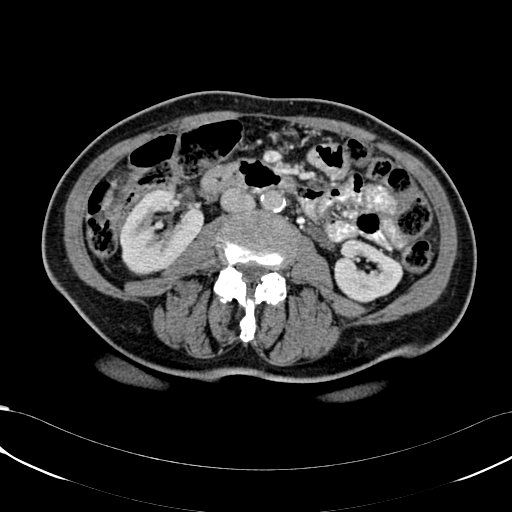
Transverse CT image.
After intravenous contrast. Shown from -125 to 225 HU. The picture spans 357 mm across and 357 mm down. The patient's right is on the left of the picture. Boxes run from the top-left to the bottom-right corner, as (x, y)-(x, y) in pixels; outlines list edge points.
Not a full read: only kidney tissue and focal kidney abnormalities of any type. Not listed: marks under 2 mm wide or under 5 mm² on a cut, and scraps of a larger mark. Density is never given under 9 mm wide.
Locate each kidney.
Right kidney tissue: (118, 186)-(206, 276), cut through its mid portion. Left kidney (332, 238)-(404, 305).
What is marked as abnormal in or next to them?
No lesion is recorded in either kidney on this cut.